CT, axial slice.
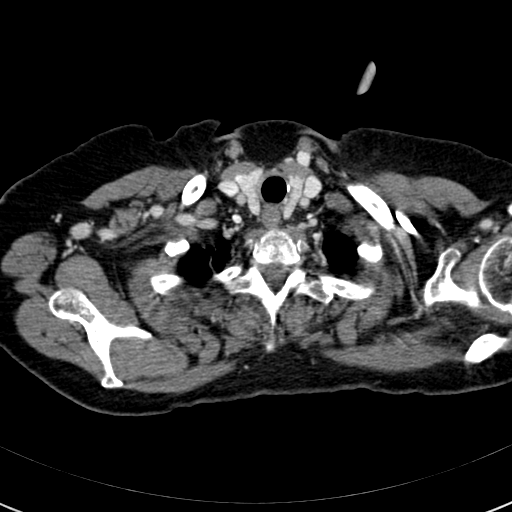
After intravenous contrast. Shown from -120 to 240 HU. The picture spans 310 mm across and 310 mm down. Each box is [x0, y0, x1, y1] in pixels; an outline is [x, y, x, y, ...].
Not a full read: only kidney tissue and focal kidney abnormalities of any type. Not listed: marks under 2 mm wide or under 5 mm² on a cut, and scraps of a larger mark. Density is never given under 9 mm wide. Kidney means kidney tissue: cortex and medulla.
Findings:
No kidney is on this slice, which lies about 24 cm above the level of the kidneys.